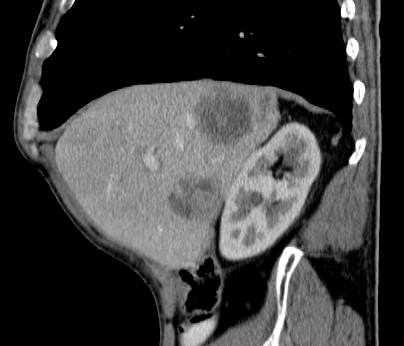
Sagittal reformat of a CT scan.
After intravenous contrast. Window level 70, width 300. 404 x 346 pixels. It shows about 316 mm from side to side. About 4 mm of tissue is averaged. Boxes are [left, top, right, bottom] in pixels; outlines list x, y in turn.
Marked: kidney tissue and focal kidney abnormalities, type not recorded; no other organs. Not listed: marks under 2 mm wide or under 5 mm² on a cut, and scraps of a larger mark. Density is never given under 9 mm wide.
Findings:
Right kidney tissue: outline [294, 121, 303, 124, 314, 135, 321, 156, 319, 174, 309, 190, 309, 194, 304, 203, 304, 208, 294, 223, 270, 248, 252, 258, 234, 261, 229, 260, 222, 255, 220, 250, 221, 221, 222, 214, 226, 204, 227, 190, 238, 177, 241, 169, 249, 157, 257, 150, 265, 146, 282, 127, 287, 123].
No focal abnormality is marked in the right kidney on this image.